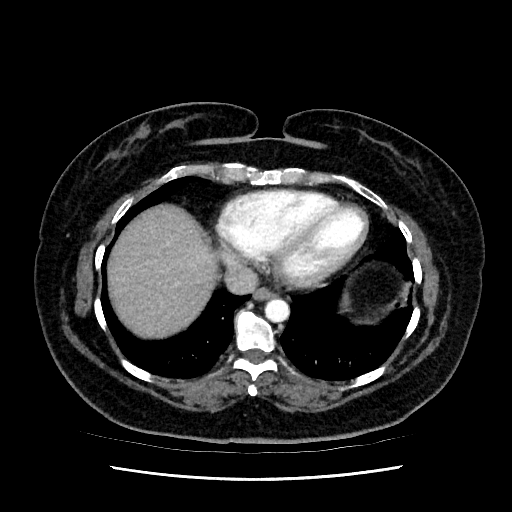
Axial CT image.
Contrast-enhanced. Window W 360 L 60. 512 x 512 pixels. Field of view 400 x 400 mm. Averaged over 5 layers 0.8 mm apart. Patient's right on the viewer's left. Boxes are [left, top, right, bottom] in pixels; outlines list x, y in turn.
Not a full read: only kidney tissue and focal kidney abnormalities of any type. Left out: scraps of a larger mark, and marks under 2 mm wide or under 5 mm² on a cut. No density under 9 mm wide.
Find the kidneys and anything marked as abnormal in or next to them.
No kidney is on this slice, which lies about 6 cm above the level of the kidneys.